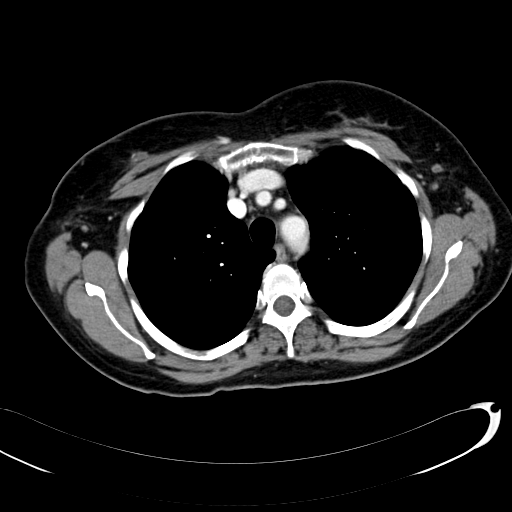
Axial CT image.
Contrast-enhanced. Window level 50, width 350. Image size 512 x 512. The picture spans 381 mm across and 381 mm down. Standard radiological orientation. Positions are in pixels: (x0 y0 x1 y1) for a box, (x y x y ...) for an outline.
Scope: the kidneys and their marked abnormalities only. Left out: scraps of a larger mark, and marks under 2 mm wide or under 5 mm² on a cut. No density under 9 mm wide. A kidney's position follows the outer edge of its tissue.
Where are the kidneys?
No kidney is on this slice, which lies roughly 21 cm above the level of the kidneys.
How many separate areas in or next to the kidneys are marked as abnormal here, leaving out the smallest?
None.